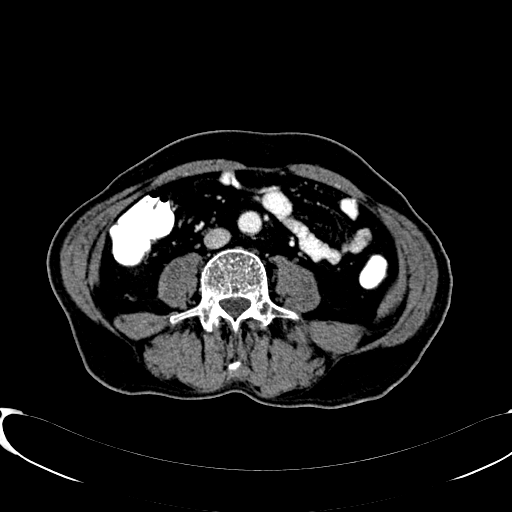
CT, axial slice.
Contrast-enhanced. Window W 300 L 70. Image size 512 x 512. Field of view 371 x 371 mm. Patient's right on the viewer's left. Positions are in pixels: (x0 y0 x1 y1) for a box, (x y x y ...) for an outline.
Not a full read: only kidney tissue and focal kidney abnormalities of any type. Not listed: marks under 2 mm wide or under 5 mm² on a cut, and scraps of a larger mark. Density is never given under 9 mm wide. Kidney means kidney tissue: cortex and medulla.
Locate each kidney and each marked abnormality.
The slice lies below the level of the kidneys, by about 3 cm; no kidney tissue is cut.